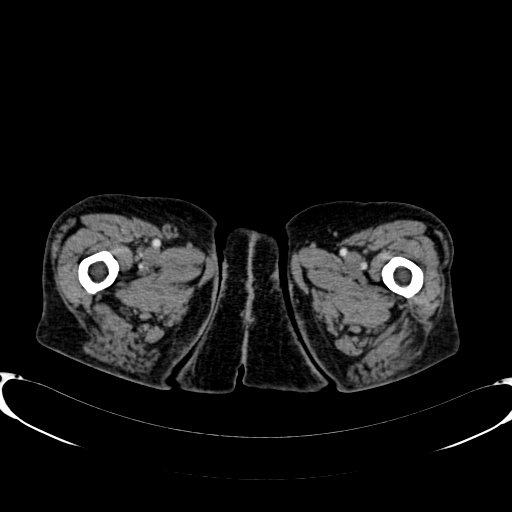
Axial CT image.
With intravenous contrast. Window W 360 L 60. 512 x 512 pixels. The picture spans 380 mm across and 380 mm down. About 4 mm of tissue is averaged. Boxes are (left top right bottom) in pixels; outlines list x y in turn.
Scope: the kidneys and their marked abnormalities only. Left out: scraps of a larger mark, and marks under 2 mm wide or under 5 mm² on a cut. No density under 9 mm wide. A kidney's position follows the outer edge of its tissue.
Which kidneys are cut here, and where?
This slice is roughly 22 cm below the level of the kidney and shows no kidney.
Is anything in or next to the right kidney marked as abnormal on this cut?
No.
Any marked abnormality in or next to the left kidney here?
No.